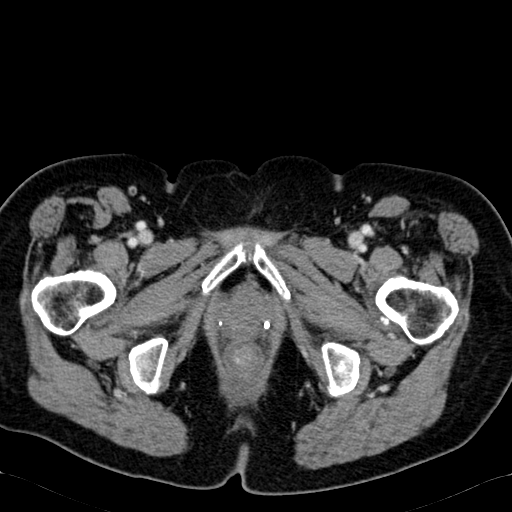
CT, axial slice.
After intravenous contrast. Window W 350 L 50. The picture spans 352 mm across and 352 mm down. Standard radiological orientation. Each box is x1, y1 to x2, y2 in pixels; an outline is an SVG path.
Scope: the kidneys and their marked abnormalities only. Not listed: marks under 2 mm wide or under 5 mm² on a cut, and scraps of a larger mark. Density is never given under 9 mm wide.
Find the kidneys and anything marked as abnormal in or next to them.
The slice lies below the level of the kidney, by about 20 cm; no kidney tissue is cut.